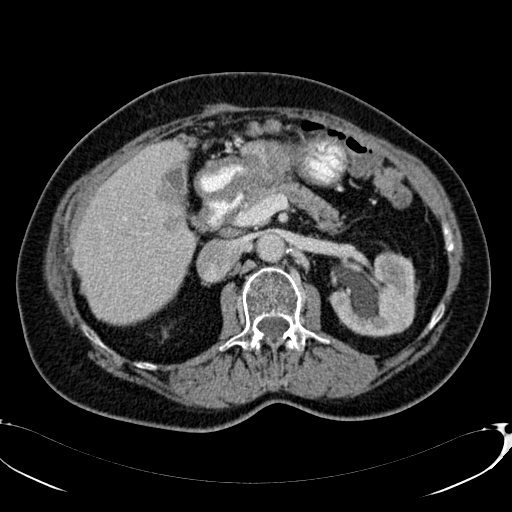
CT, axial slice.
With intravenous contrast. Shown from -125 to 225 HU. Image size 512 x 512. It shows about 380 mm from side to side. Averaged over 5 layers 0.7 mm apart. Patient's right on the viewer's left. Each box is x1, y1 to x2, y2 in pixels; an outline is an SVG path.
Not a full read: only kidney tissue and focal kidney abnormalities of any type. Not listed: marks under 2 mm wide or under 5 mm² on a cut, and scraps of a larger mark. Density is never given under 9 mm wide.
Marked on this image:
The right kidney ends at about this level. Left kidney tissue: x1=328 y1=251 x2=418 y2=338, at the level of its middle third.
No focal abnormality is marked in the left kidney on this image.